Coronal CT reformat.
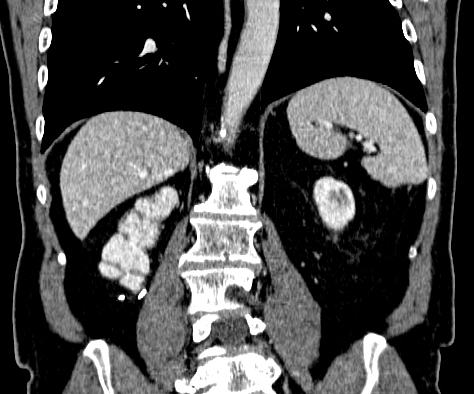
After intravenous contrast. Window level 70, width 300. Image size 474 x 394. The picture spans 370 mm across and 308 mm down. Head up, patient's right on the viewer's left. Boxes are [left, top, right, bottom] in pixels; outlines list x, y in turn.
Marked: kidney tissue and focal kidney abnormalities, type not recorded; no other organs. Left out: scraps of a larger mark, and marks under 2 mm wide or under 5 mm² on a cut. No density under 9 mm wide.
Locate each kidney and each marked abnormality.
The right kidney is not seen on this cut. Left kidney tissue: outline [322, 177, 331, 177, 335, 180, 342, 181, 351, 189, 353, 194, 354, 215, 344, 226, 340, 228, 329, 226, 320, 215, 319, 207, 317, 205, 315, 198, 315, 184].
No focal abnormality is marked in the left kidney on this image.